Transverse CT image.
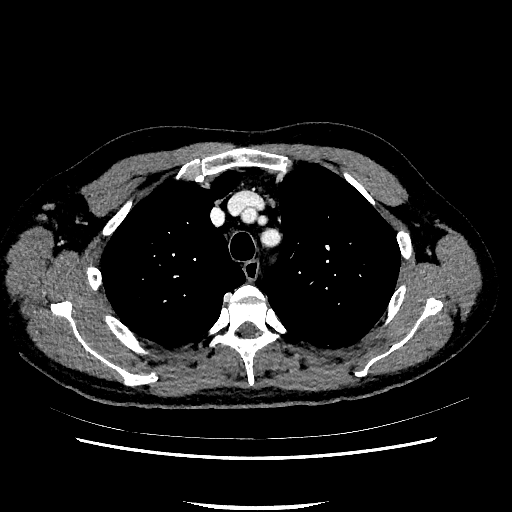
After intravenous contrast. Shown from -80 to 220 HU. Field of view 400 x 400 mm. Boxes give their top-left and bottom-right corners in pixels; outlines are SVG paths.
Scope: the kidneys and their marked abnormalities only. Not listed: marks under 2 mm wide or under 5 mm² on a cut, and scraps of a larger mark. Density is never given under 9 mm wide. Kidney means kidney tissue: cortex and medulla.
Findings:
No kidney is on this slice, which lies roughly 21 cm above the level of the kidneys.